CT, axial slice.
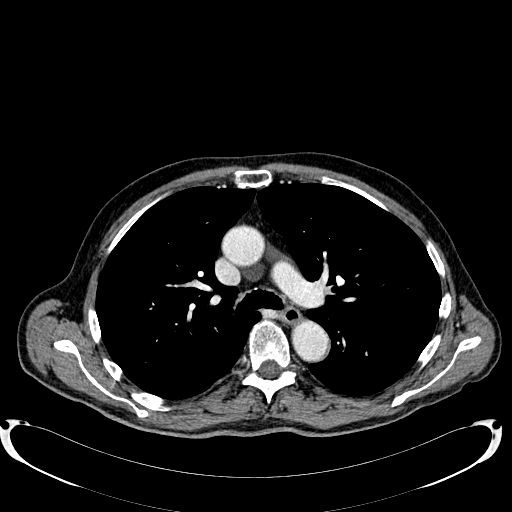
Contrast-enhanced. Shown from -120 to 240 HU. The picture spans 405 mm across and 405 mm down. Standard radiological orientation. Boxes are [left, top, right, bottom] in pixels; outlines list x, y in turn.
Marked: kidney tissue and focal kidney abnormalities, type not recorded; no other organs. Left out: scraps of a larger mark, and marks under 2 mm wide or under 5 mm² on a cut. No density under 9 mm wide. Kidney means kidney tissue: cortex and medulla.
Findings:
No kidney is on this slice, which lies about 19 cm above the level of the kidney.